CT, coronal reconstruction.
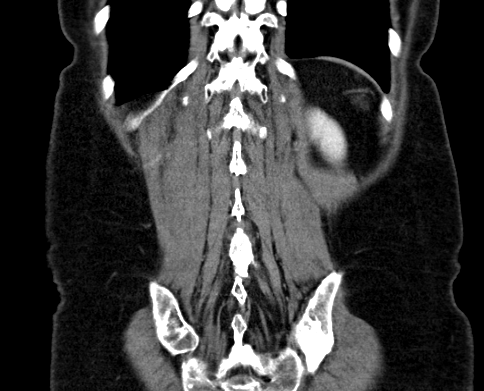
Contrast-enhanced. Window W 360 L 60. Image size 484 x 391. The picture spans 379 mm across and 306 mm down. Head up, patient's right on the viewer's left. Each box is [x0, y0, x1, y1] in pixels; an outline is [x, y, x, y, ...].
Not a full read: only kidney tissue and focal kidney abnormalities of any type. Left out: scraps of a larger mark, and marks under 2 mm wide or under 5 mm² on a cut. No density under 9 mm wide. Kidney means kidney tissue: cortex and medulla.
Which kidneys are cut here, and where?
The right kidney is not seen on this cut. Left kidney [308, 111, 348, 163].
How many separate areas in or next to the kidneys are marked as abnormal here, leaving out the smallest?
None.
The left kidney shows no marked focal abnormality here.